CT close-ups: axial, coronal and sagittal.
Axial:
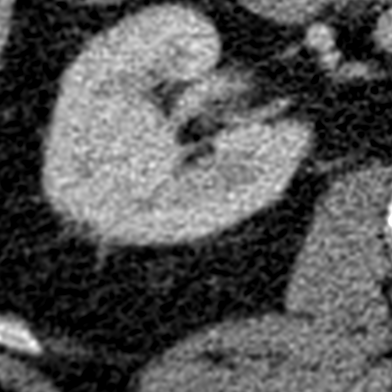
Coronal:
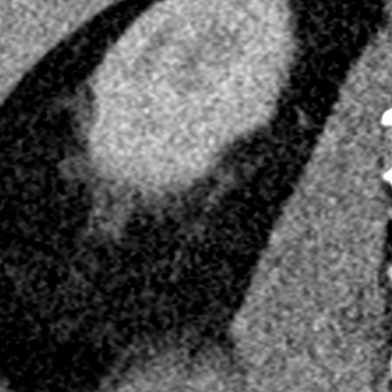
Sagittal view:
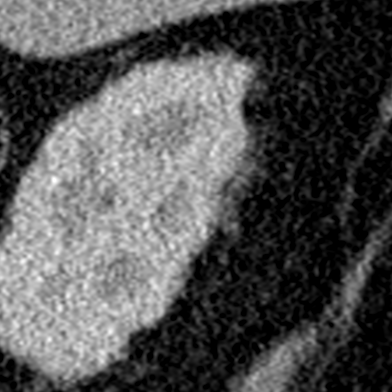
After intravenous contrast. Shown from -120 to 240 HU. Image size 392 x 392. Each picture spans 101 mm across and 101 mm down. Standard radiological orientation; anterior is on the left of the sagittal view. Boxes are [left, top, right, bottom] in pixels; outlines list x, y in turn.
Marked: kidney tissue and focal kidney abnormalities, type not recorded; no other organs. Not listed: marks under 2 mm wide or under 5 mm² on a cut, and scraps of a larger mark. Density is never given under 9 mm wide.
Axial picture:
Right kidney tissue: [39, 1, 314, 250]; the slice crosses its mid portion.
The right kidney shows no marked abnormality here.
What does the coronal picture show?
Right kidney [75, 0, 303, 199] (partly outside the picture).
No abnormality is recorded in the right kidney on this cut.
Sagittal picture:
Right kidney [0, 48, 260, 379].
No focal abnormality is marked in the right kidney on this image.